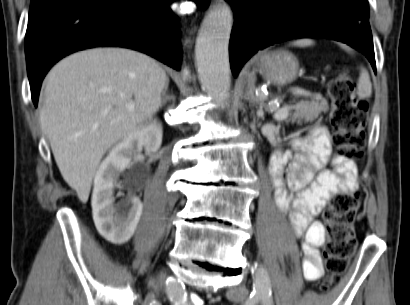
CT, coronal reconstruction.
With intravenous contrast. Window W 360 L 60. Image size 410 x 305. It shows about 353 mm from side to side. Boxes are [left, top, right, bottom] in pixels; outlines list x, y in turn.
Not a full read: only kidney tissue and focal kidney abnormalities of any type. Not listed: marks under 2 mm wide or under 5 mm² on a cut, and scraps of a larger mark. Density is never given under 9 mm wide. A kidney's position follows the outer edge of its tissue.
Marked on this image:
Right kidney [90, 122, 163, 246]. The left kidney is not seen on this cut.
[{"finding": "lesion", "kidney": "right", "site": "lower pole", "size": "5 by 4 mm", "location": "[105, 224, 111, 232]"}]